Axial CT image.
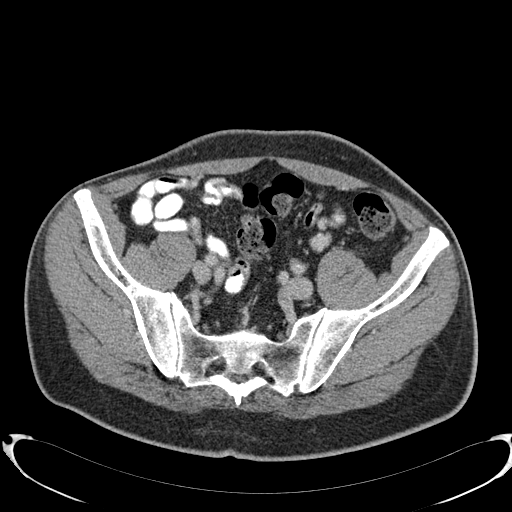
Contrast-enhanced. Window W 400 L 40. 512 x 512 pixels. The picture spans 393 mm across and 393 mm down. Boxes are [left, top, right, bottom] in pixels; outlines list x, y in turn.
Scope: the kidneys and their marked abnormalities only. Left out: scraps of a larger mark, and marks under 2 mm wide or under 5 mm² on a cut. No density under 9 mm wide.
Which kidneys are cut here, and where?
No kidney is on this slice, which lies about 9 cm below the level of the kidneys.
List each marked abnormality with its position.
None.